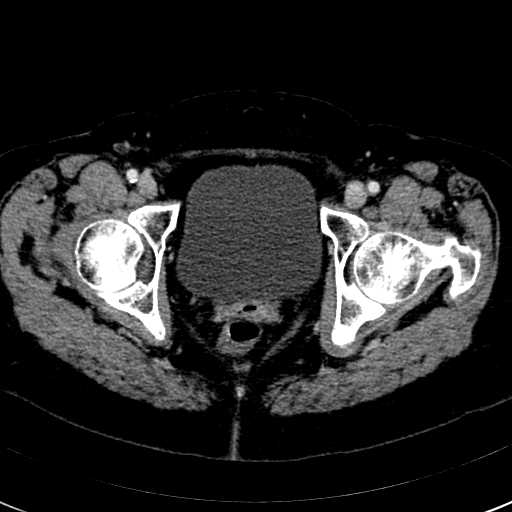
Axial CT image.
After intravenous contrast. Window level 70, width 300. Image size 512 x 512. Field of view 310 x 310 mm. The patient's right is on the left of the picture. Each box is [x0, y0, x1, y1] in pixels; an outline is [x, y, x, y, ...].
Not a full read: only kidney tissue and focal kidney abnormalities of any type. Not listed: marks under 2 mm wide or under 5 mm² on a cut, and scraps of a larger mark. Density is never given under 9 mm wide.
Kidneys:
This slice is roughly 20 cm below the level of the kidneys and shows no kidney.